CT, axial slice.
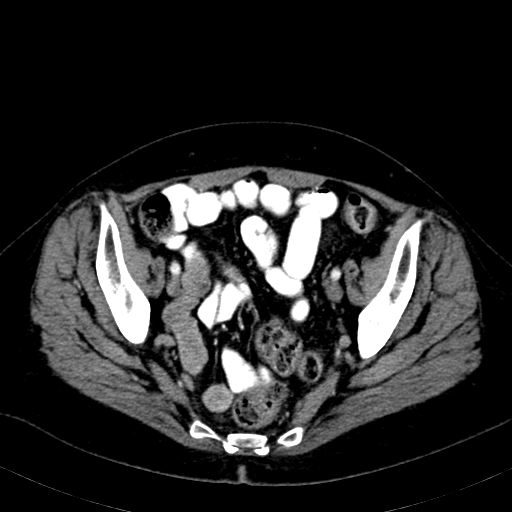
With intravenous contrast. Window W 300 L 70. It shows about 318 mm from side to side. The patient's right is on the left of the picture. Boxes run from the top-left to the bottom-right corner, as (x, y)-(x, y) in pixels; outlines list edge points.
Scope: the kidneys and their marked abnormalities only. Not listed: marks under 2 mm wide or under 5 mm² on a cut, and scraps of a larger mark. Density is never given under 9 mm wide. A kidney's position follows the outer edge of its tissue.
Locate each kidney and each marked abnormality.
No kidney is on this slice, which lies roughly 14 cm below the level of the kidneys.